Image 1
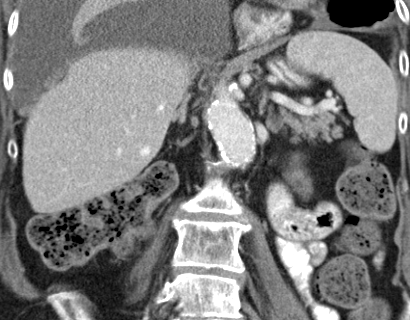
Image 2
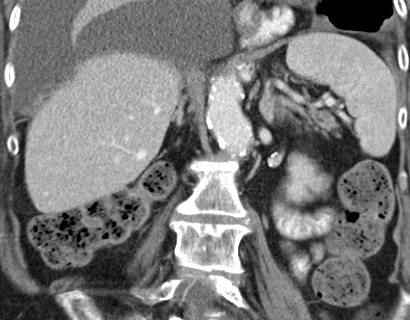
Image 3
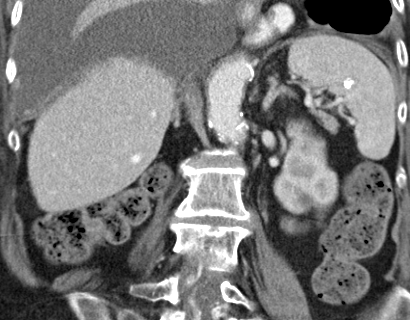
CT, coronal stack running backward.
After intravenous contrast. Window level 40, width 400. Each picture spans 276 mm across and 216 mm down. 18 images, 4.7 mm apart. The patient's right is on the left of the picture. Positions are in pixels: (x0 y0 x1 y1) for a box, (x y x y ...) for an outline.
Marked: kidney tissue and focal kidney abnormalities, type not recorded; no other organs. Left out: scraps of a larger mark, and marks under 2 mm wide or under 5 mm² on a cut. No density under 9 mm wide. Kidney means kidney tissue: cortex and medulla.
Left kidney: first seen on image 2. Image 3: left kidney outline (291 123 301 123 307 132 321 139 325 144 326 162 329 167 334 171 337 177 337 195 329 208 313 209 310 207 311 202 308 195 306 193 303 193 299 195 297 199 301 206 306 211 295 213 288 210 281 203 276 195 275 182 283 170 285 157 290 144 290 140 288 137 288 126). A lesion on the left continues beyond image 3.
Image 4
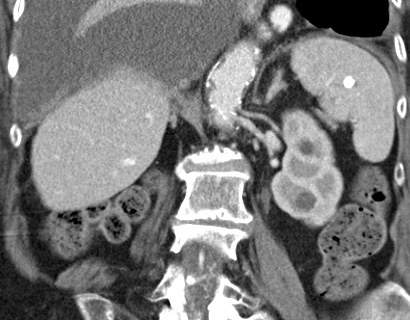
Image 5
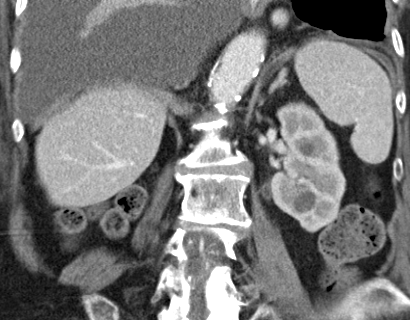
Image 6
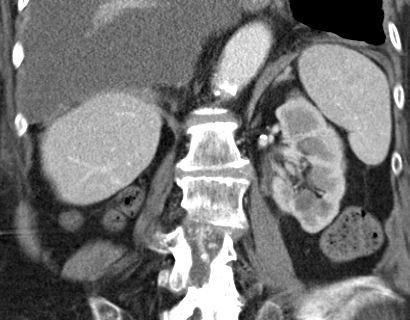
Image 5: left kidney (269 101 347 234). The left kidney has a lesion of 11 x 10 mm, anterior mid portion, seen from image 4 to 5; on image 4 it is at (298 140 316 156); mean about 5 HU, close to water in density, lower than the kidney tissue beside it (about 125 HU). The left kidney has a lesion of 18 x 14 mm, anterior lower pole, on images 3 to 6, widest on image 4 at outline (302 192 312 192 313 194 314 207 312 211 308 214 295 213 293 211 294 199 299 193); about 25 HU inside, darker than the nearby kidney tissue (about 120 HU).
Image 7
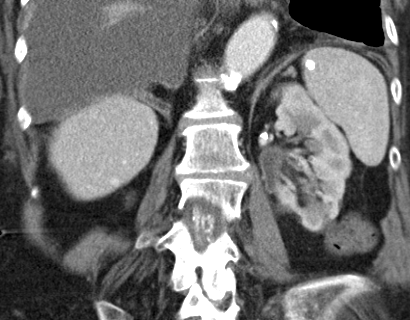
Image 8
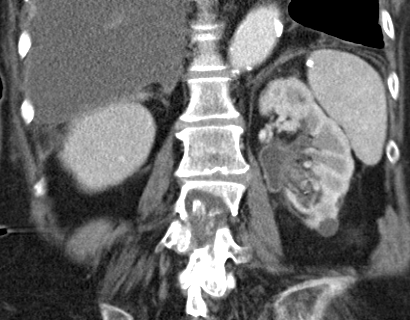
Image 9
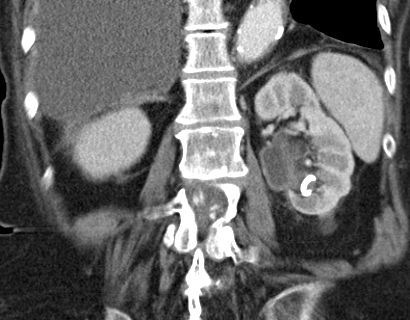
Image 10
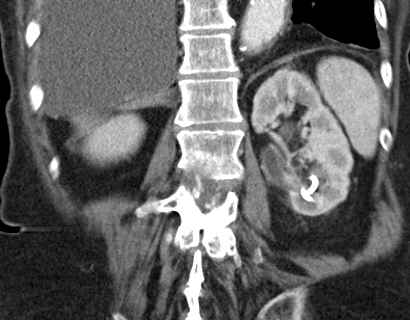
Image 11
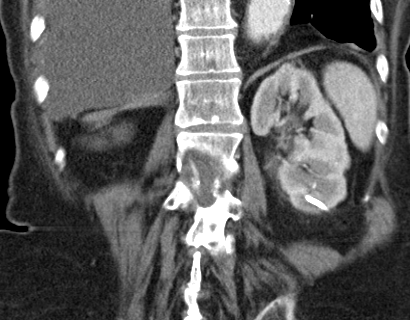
On image 7, left kidney outline (292 84 297 84 304 89 312 102 323 111 324 117 333 123 341 133 347 143 348 155 351 162 350 174 346 182 344 195 336 219 330 219 329 216 326 214 324 215 324 222 322 227 317 232 307 229 302 223 299 216 280 197 281 192 292 190 299 196 301 205 309 205 320 197 318 195 319 191 309 183 309 173 312 170 312 164 310 160 312 153 307 147 309 138 306 135 299 132 287 132 287 129 279 120 277 115 282 89 285 86). Left renal lesion, seen on image 8, (300 97 306 102); smaller than 5 mm in this plane. The left kidney has a lesion of 16 x 14 mm, lower pole, seen from image 7 to 9; on image 8 it is at outline (325 216 330 216 339 221 339 228 337 232 330 237 322 237 317 233 317 227 322 224 322 221); attenuation near 5 HU, darker than the nearby kidney tissue (about 120 HU). A further lesion on the left goes on past image 11.
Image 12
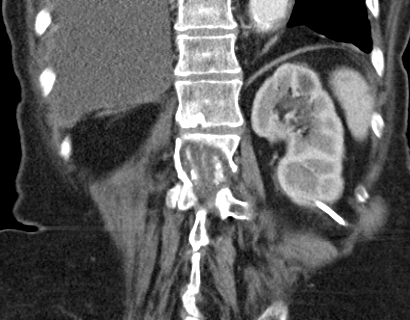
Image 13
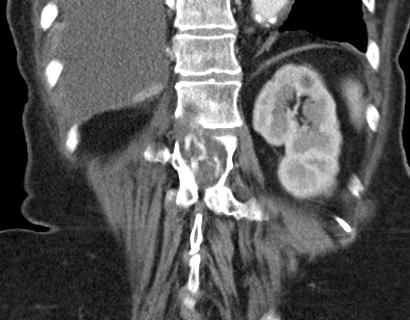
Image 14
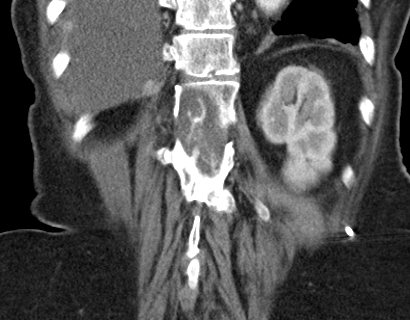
On image 12, left kidney (249 61 346 208). Lesion of the left kidney, lateral upper pole, 14 x 10 mm, on images 11 to 13, widest on image 12 at (295 74 316 94); about 15 HU inside, hypodense to the adjacent parenchyma (110 HU).
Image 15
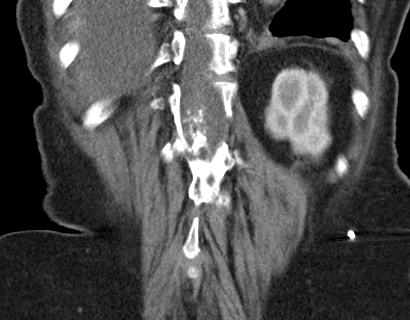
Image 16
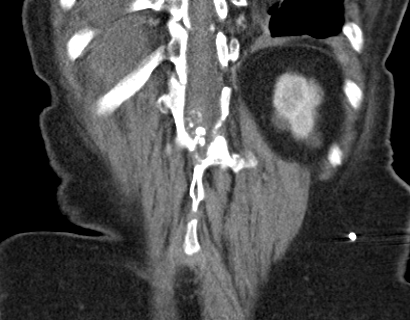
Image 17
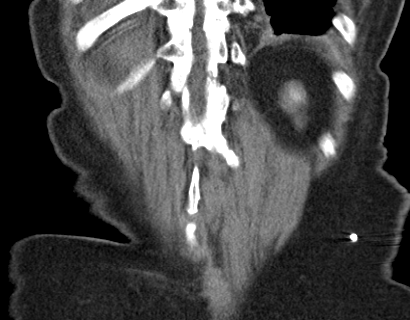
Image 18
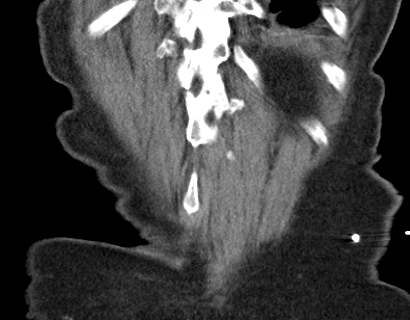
No lesion is marked on images 15 to 18. The left kidney ends on image 17.
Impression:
The right renal fossa holds no kidney.
The left kidney measures about 12 cm from pole to pole (tissue volume about 180 mL), with five marked lesions seen on these images.